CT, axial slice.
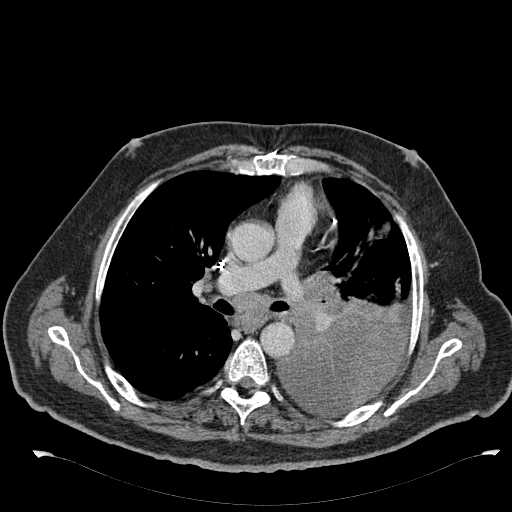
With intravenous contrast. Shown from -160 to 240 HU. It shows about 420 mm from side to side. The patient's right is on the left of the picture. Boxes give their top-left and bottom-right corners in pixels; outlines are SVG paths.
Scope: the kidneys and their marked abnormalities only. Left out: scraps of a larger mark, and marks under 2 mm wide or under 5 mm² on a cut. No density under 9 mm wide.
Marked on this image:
This slice is about 17 cm above the level of the kidneys and shows no kidney.